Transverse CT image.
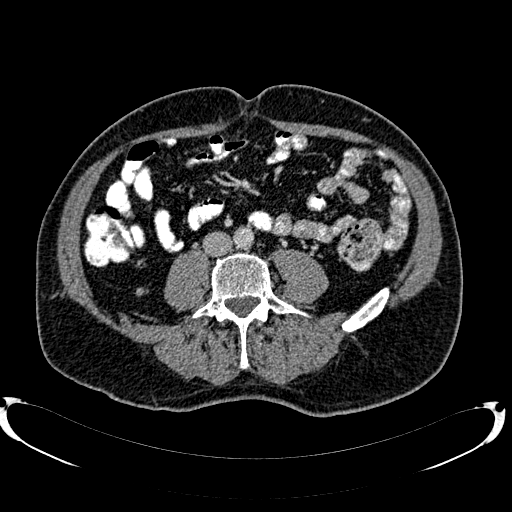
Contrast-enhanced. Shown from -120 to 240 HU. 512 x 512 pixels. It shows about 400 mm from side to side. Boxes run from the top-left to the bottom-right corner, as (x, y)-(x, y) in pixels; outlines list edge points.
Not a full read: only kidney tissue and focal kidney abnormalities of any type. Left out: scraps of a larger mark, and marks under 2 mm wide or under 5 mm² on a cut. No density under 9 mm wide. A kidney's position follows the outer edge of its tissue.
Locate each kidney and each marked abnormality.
This slice is less than 3 cm below the level of the kidneys and shows no kidney.